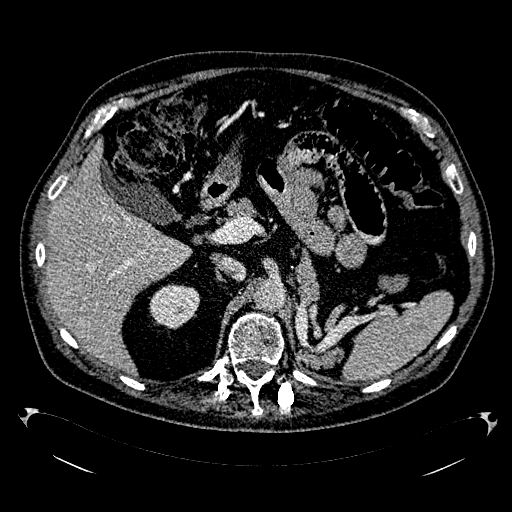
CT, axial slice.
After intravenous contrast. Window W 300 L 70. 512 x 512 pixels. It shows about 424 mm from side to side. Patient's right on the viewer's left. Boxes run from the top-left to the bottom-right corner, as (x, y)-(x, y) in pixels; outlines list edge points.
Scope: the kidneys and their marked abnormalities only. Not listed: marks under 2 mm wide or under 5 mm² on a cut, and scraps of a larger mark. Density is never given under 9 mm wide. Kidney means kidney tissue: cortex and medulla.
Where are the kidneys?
The right renal parenchyma is at (149, 284)-(200, 329); the slice crosses its upper pole. The left kidney is not seen on this cut.
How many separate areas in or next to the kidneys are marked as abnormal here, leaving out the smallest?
None.
No lesion is recorded in the right kidney on this cut.